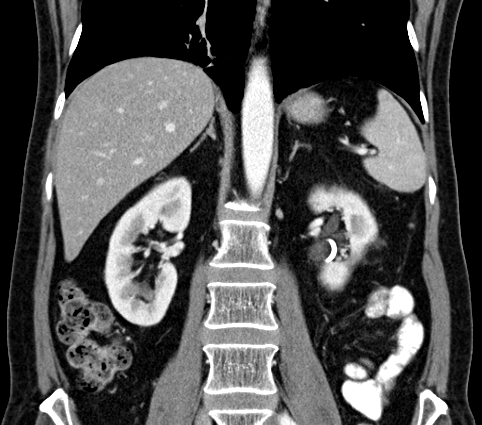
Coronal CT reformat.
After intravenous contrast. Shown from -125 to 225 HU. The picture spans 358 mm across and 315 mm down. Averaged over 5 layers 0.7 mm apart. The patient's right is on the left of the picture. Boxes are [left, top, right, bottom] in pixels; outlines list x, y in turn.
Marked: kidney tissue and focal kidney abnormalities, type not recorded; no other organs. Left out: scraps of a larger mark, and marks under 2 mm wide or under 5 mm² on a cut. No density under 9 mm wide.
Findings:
Right kidney [103, 176, 193, 329]. Left kidney [307, 186, 380, 292].
No focal abnormality is marked in either kidney on this image.